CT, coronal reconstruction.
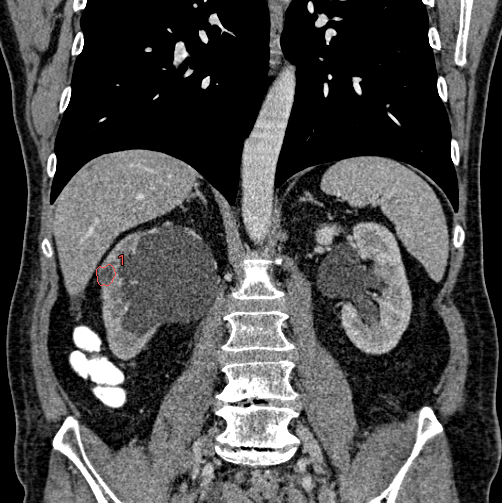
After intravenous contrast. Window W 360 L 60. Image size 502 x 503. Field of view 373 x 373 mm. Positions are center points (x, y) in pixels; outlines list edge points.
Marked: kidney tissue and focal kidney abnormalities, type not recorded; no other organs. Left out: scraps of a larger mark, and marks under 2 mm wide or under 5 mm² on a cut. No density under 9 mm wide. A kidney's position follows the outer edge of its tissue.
Right kidney tissue: outline (131, 234) (140, 234) (141, 239) (134, 253) (126, 259) (119, 272) (122, 278) (122, 300) (129, 306) (125, 320) (123, 322) (123, 325) (127, 330) (139, 333) (143, 333) (153, 327) (155, 331) (145, 345) (145, 347) (135, 357) (128, 360) (122, 360) (119, 359) (113, 353) (108, 343) (108, 333) (106, 331) (106, 326) (103, 320) (102, 284) (108, 284) (111, 281) (114, 274) (110, 266) (102, 270) (100, 265) (107, 258) (114, 247) (121, 240). Left kidney tissue: in two parts, outline (327, 225) (334, 227) (336, 233) (329, 243) (320, 244) (317, 242) (317, 234) (323, 227) and outline (360, 224) (381, 225) (392, 233) (400, 250) (401, 260) (405, 269) (406, 278) (408, 280) (410, 288) (410, 293) (412, 295) (412, 313) (410, 315) (408, 328) (405, 330) (396, 347) (392, 351) (381, 355) (370, 355) (364, 353) (356, 347) (347, 336) (342, 324) (342, 309) (343, 304) (345, 303) (351, 303) (358, 310) (362, 317) (362, 320) (366, 323) (368, 323) (371, 320) (378, 321) (379, 314) (381, 312) (381, 304) (379, 299) (382, 295) (382, 290) (385, 286) (382, 280) (374, 274) (374, 264) (368, 258) (362, 258) (361, 254) (358, 252) (356, 248) (354, 231) (355, 227).
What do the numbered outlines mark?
1. The right kidney has a focal lesion of 15 mm, mean about 10 HU, darker than the nearby kidney tissue (about 75 HU).